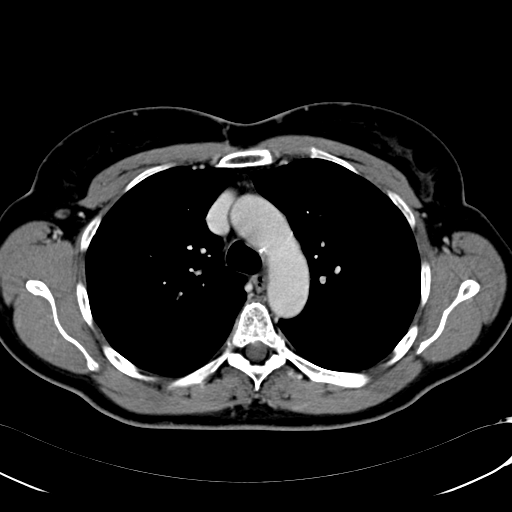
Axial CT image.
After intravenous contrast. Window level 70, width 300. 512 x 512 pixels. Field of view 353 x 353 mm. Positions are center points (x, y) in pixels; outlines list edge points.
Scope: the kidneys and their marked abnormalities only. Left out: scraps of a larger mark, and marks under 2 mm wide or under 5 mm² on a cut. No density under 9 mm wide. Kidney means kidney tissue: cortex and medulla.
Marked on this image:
No kidney is on this slice, which lies about 18 cm above the level of the kidneys.